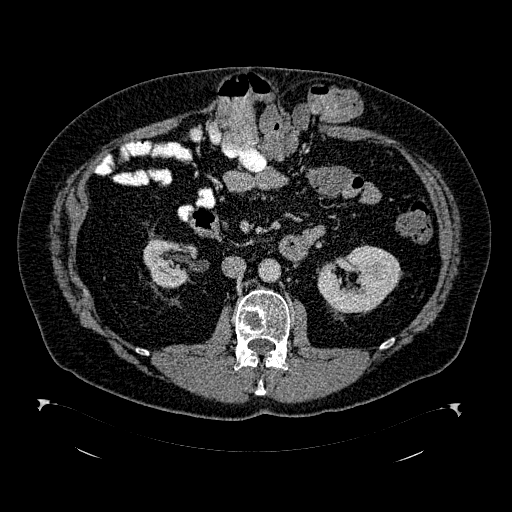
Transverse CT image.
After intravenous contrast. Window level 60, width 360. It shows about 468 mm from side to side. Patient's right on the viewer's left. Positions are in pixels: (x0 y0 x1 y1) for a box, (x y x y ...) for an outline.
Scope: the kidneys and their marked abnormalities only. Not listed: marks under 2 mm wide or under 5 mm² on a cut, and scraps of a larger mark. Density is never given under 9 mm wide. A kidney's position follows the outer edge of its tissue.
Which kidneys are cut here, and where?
The right renal parenchyma is at (142 238 198 291); the slice crosses its interpolar region. Left kidney (316 244 402 315), at the level of its interpolar region.
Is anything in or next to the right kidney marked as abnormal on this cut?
No. The right kidney shows no marked focal lesion here.
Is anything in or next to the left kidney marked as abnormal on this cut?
No. No focal lesion is recorded in the left kidney on this cut.